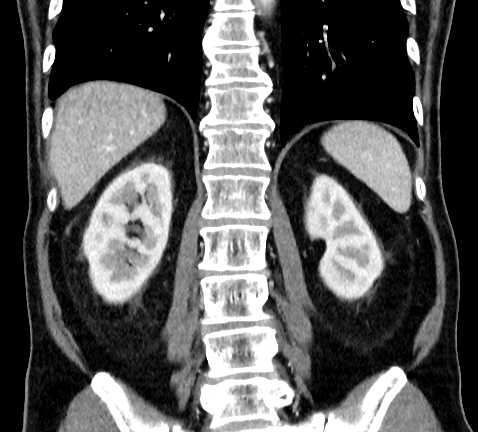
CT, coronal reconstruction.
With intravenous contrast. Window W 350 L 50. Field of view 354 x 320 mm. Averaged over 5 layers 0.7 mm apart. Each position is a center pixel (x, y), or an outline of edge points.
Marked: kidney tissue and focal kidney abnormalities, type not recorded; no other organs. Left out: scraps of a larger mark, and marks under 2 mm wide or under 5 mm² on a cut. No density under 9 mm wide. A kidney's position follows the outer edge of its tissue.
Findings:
Right kidney tissue: outline (142, 162) (154, 162) (159, 165) (162, 165) (169, 172) (171, 180) (173, 210) (170, 221) (168, 240) (166, 242) (164, 251) (161, 255) (156, 268) (141, 289) (131, 299) (122, 303) (112, 303) (107, 301) (95, 289) (92, 283) (90, 276) (90, 265) (83, 251) (84, 234) (90, 222) (93, 210) (106, 190) (106, 188) (122, 172) (126, 170) (132, 170) (134, 167). Left kidney tissue: outline (320, 175) (332, 178) (350, 196) (356, 208) (363, 216) (372, 231) (383, 255) (384, 267) (380, 276) (374, 281) (368, 293) (357, 299) (347, 300) (341, 298) (336, 295) (324, 282) (320, 274) (320, 263) (326, 251) (326, 243) (322, 239) (312, 237) (307, 230) (307, 206) (311, 197) (312, 187) (316, 177).
No focal abnormality is marked in the left kidney on this image.